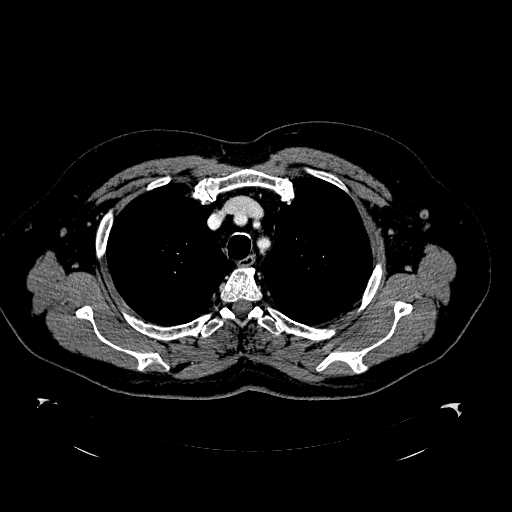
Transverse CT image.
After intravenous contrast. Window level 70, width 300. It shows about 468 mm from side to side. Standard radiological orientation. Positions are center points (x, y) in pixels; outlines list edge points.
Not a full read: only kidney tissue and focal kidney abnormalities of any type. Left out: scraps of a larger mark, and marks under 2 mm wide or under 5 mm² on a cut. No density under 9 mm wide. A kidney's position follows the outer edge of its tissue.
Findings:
The slice lies above the level of the kidneys, by roughly 21 cm; no kidney tissue is cut.